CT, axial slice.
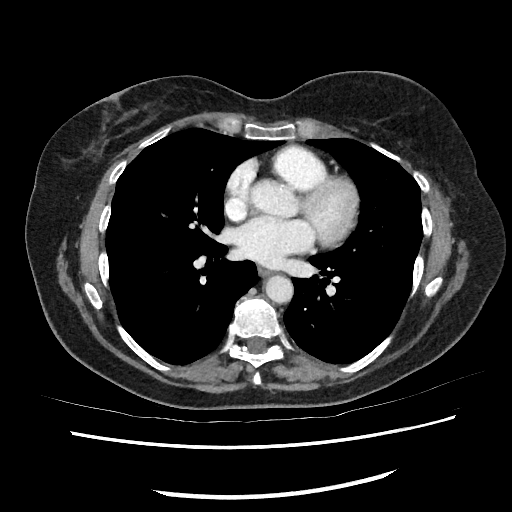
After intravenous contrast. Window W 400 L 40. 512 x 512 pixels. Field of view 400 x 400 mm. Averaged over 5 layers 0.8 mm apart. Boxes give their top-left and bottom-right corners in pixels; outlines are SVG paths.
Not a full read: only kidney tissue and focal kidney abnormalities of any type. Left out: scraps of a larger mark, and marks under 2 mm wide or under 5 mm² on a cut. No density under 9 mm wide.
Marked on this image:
The slice lies above the level of the kidneys, by about 9 cm; no kidney tissue is cut.